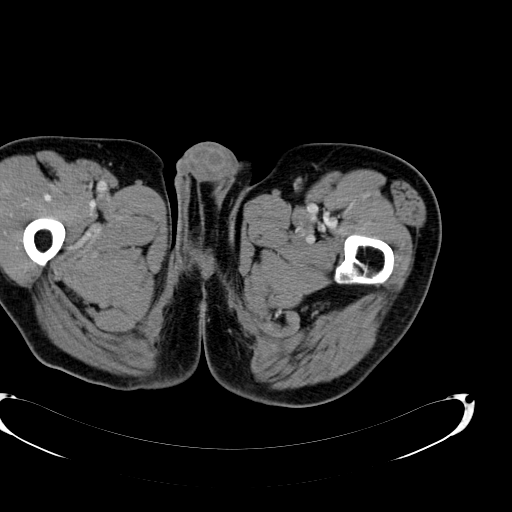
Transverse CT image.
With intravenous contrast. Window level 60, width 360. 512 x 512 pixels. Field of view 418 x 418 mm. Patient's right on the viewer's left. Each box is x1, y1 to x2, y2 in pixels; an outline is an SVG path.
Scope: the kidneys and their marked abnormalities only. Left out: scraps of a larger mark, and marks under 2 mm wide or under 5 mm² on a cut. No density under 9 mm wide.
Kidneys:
No kidney is on this slice, which lies roughly 24 cm below the level of the kidneys.